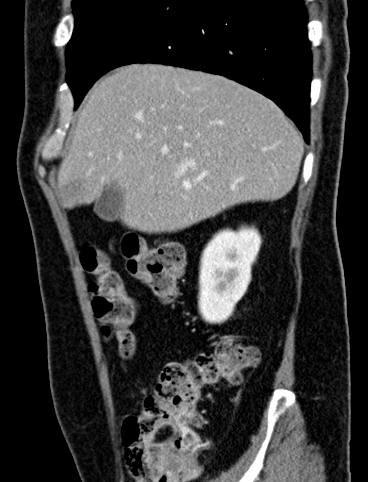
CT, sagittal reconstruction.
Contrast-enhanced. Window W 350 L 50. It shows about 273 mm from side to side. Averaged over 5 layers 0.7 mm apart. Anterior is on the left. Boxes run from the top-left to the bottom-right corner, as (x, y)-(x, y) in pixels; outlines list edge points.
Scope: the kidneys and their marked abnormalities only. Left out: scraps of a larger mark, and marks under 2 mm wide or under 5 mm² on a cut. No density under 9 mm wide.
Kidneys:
The right renal parenchyma is at (197, 226)-(264, 324).
No lesion is recorded in the right kidney on this cut.